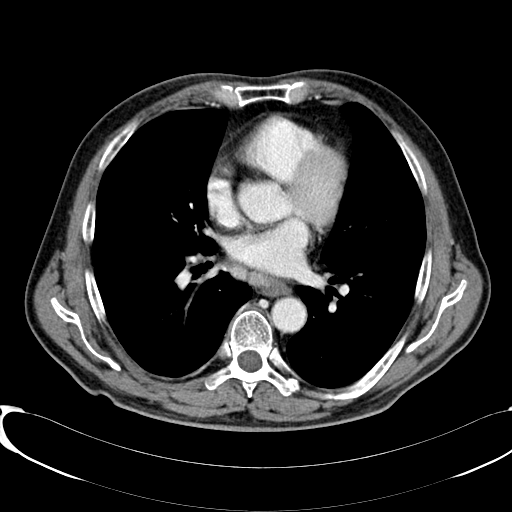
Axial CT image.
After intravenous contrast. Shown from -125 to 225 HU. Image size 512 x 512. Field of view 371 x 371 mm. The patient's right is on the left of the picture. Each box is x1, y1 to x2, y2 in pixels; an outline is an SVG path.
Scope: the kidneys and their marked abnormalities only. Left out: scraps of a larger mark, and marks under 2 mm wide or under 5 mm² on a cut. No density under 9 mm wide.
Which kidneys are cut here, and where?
This slice is about 12 cm above the level of the kidneys and shows no kidney.
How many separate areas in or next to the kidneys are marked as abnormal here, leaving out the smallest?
None.